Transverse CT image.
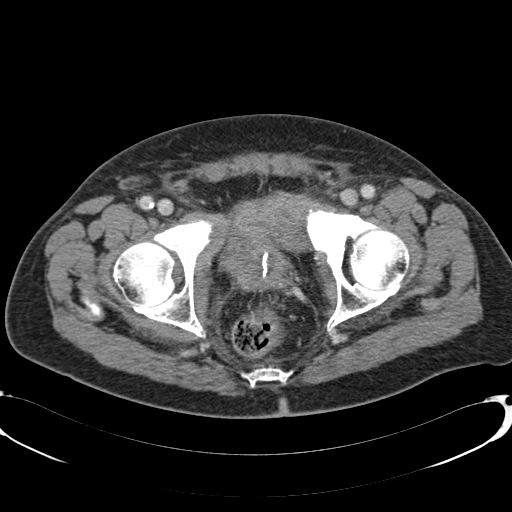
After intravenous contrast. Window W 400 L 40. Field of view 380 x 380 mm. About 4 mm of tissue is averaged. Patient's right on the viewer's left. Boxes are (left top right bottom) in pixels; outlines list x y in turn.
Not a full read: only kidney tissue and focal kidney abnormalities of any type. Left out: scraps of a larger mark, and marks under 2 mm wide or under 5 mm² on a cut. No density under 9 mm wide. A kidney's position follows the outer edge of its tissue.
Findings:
This slice is roughly 17 cm below the level of the kidneys and shows no kidney.